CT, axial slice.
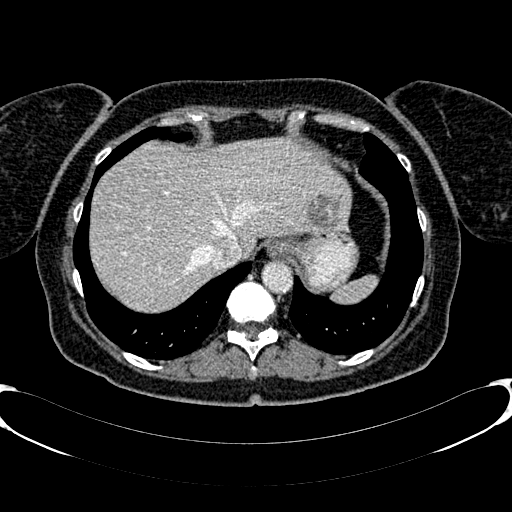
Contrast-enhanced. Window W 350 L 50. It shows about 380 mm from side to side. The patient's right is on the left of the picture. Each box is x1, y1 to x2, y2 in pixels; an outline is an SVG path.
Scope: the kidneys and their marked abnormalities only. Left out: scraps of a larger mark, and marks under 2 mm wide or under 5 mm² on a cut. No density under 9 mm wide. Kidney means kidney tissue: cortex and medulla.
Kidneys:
No kidney is on this slice, which lies about 6 cm above the level of the kidney.